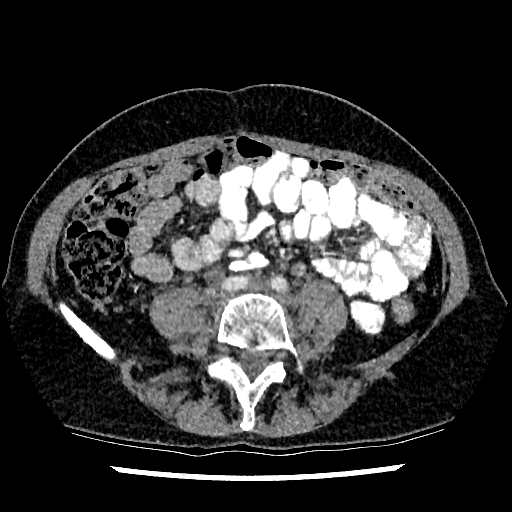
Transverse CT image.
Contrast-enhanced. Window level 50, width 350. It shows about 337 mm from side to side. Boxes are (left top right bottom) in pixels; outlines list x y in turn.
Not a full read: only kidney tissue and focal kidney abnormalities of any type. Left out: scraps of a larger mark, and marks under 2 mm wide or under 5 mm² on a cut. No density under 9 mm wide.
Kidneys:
The slice lies below the level of the kidneys, by less than 3 cm; no kidney tissue is cut.